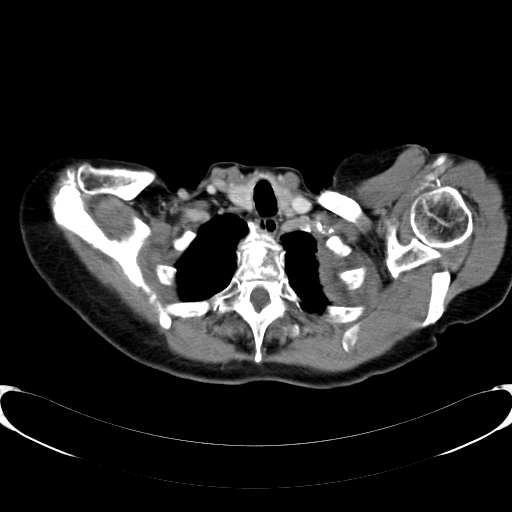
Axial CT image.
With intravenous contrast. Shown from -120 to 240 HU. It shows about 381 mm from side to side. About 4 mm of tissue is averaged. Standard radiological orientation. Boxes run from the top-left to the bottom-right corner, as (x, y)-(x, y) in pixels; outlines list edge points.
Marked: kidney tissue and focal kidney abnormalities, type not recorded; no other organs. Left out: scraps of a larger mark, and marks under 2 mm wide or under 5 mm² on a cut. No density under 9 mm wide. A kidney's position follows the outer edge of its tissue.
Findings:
The slice lies above the level of the kidneys, by about 19 cm; no kidney tissue is cut.